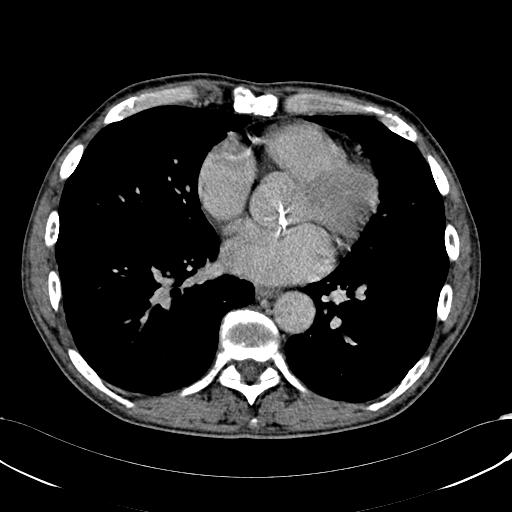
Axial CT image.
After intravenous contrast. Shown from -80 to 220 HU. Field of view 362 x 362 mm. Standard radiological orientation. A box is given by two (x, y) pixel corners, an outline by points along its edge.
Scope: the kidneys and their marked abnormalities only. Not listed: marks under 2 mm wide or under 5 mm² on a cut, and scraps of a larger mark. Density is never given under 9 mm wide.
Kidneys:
The slice lies above the level of the kidneys, by about 9 cm; no kidney tissue is cut.